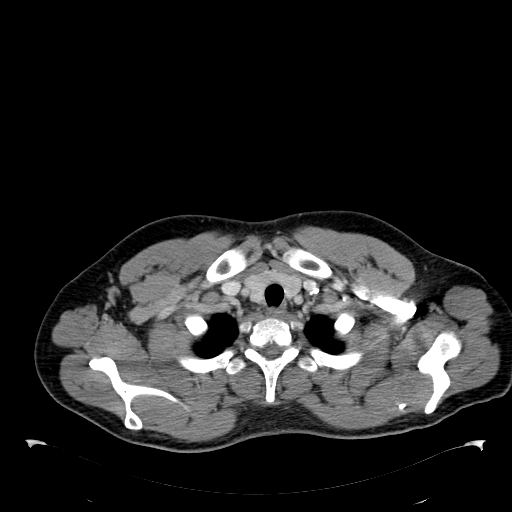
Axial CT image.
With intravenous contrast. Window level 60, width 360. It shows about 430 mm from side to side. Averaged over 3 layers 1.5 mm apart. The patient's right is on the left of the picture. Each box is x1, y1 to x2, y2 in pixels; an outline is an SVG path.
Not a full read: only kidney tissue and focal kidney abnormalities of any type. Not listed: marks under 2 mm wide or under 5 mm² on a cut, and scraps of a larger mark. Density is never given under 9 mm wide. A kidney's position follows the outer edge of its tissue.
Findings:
This slice is roughly 26 cm above the level of the kidneys and shows no kidney.